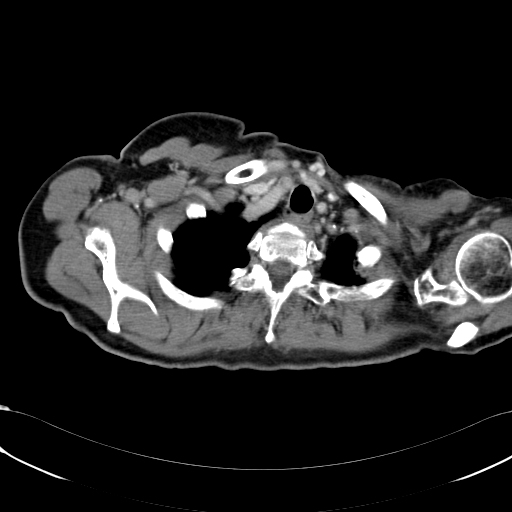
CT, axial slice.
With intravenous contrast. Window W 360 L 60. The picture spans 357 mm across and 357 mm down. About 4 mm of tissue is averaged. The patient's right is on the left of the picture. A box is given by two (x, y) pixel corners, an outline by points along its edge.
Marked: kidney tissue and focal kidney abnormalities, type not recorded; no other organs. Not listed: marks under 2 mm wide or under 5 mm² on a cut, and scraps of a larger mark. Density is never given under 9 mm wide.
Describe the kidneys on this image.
No kidney is on this slice, which lies about 26 cm above the level of the kidneys.